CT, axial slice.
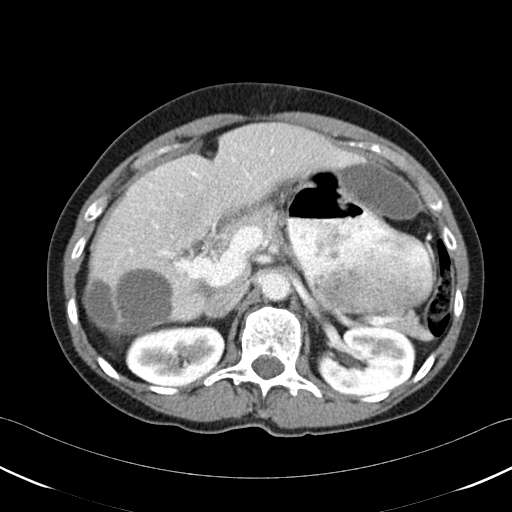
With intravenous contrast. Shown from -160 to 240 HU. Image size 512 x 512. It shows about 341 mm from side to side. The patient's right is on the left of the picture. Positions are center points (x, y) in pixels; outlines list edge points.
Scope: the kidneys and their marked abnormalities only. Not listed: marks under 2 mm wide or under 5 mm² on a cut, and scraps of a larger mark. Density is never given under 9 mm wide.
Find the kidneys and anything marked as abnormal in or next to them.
Right kidney tissue: outline (195, 328) (211, 328) (215, 330) (219, 335) (220, 334) (222, 336) (225, 345) (225, 349) (221, 354) (220, 359) (213, 368) (203, 377) (198, 378) (196, 381) (191, 381) (188, 384) (180, 386) (156, 385) (136, 375) (128, 367) (128, 351) (132, 344) (140, 337) (152, 333) (158, 333) (158, 331) (178, 331), cut through its upper pole. Left kidney tissue: outline (357, 328) (390, 329) (390, 331) (394, 331) (408, 339) (414, 350) (414, 361) (411, 375) (407, 379) (407, 381) (404, 381) (403, 384) (401, 383) (398, 386) (377, 394) (359, 395) (341, 393) (325, 379) (323, 374) (322, 361) (326, 357) (330, 357) (339, 364) (339, 366) (346, 367) (355, 371) (362, 372) (370, 367) (368, 362) (369, 356) (366, 353) (355, 353) (346, 348) (344, 345) (345, 334) (349, 330), cut through its interpolar region.
No focal lesion is recorded in either kidney on this cut.